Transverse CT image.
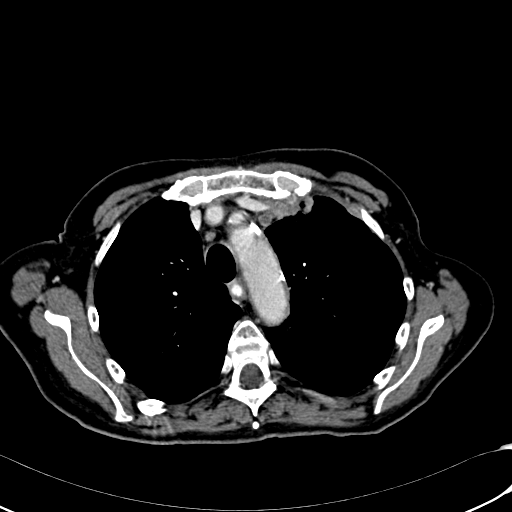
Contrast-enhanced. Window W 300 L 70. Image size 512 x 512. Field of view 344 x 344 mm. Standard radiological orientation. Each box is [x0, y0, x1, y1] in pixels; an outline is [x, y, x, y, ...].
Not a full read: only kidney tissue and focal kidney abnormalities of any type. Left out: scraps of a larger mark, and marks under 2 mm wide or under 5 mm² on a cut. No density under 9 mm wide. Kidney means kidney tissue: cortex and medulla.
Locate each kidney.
This slice is about 18 cm above the level of the kidneys and shows no kidney.
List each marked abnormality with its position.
None.